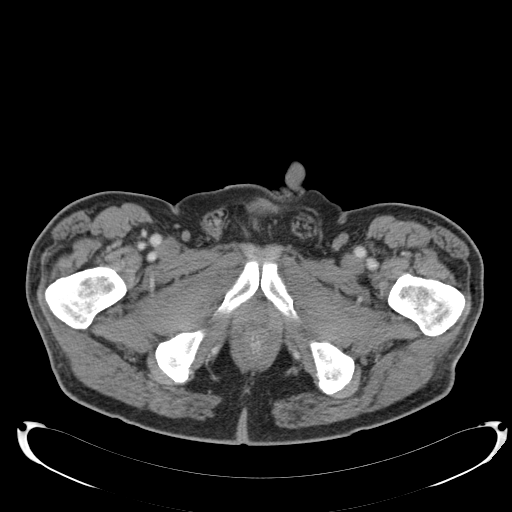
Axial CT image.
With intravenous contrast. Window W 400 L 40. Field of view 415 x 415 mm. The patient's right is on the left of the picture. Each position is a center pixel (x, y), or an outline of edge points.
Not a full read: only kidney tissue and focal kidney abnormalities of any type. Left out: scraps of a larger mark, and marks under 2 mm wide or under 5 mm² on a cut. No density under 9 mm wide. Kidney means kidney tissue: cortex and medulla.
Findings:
This slice is about 21 cm below the level of the kidneys and shows no kidney.